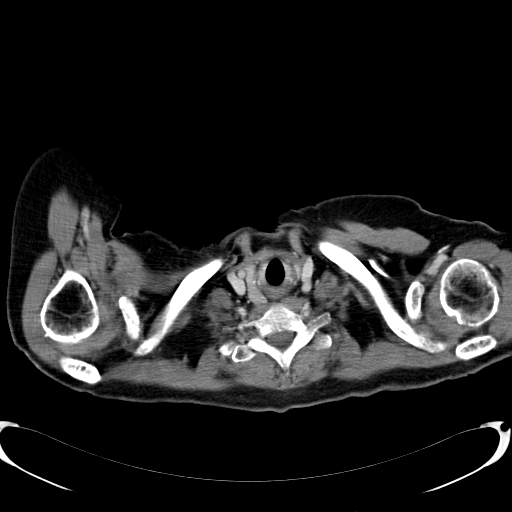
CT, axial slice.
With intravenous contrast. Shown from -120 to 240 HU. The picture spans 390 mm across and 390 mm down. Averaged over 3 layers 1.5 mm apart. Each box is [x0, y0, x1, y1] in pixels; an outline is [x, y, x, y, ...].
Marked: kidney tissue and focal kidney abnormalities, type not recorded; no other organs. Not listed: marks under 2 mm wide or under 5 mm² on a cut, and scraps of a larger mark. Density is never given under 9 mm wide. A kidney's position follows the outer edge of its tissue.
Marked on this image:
The slice lies above the level of the kidney, by roughly 27 cm; no kidney tissue is cut.